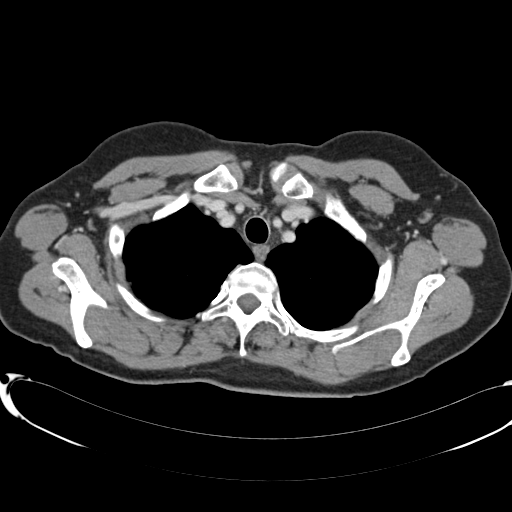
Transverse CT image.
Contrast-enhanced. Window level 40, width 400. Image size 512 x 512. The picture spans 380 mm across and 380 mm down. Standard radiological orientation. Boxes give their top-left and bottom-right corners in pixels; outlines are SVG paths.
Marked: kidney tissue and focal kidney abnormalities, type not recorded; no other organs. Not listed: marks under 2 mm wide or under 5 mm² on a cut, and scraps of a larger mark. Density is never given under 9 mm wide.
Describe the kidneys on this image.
This slice is about 26 cm above the level of the kidneys and shows no kidney.